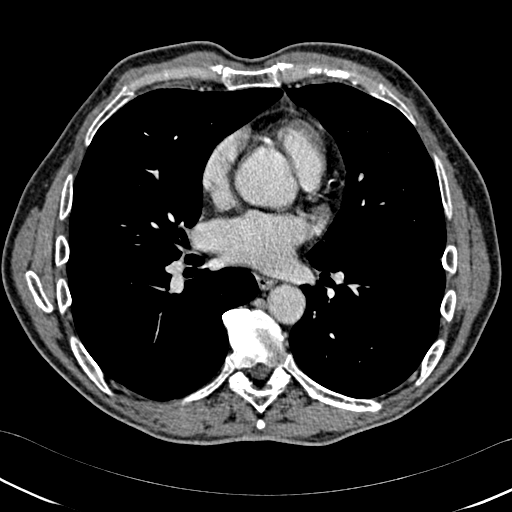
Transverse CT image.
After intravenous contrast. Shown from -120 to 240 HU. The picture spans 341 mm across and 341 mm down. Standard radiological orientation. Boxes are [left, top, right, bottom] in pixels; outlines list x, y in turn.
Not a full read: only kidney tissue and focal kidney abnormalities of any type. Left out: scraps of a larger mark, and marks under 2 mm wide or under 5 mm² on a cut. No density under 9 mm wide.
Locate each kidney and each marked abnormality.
No kidney is on this slice, which lies roughly 10 cm above the level of the kidneys.